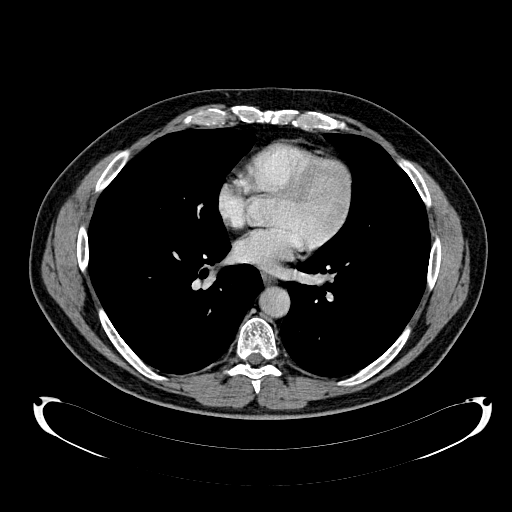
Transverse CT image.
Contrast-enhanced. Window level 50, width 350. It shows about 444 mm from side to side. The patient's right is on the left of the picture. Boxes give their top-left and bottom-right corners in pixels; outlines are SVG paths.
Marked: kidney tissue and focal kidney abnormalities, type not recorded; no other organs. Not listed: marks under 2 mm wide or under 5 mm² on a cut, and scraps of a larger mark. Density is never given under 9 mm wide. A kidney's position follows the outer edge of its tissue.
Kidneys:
The slice lies above the level of the kidneys, by roughly 13 cm; no kidney tissue is cut.